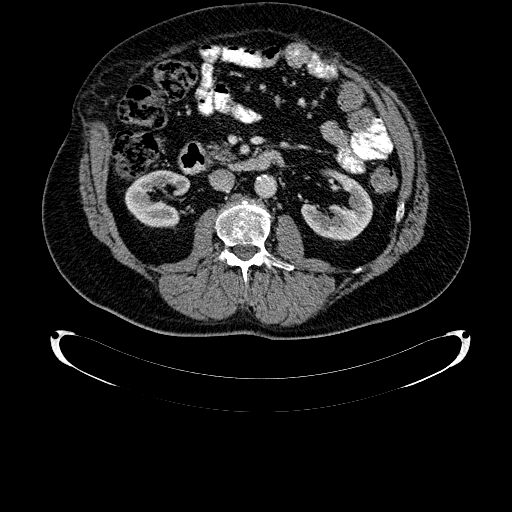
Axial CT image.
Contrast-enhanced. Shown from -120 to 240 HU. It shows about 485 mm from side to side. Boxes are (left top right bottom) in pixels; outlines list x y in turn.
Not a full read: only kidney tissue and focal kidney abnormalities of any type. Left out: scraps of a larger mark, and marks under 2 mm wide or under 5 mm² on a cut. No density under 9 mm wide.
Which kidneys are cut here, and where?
Right kidney tissue: (124 168 192 229). The left renal parenchyma is at (299 170 375 243); the slice crosses its mid portion.
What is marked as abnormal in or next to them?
No focal abnormality is marked in either kidney on this image.